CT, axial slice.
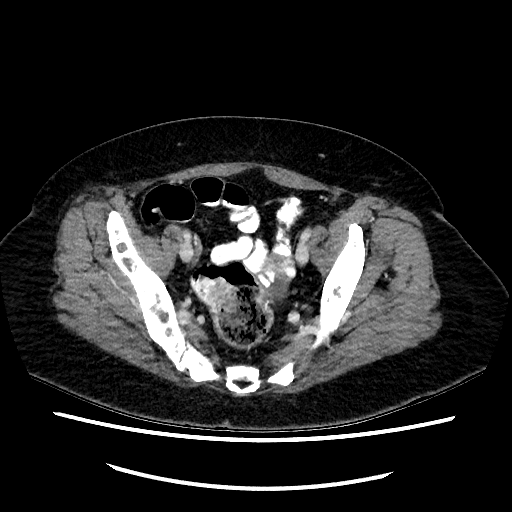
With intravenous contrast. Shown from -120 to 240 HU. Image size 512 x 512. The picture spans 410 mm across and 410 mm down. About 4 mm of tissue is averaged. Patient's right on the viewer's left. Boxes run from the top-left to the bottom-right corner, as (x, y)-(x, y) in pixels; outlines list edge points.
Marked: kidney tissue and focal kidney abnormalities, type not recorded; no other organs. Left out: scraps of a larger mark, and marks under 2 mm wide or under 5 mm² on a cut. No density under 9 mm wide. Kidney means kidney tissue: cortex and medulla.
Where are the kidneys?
The slice lies below the level of the kidneys, by roughly 8 cm; no kidney tissue is cut.
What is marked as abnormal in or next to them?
None.